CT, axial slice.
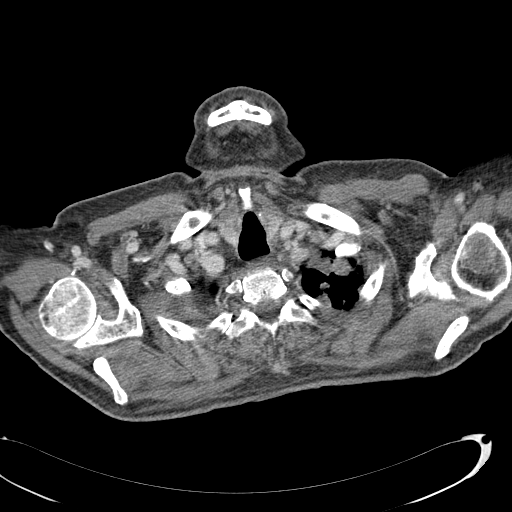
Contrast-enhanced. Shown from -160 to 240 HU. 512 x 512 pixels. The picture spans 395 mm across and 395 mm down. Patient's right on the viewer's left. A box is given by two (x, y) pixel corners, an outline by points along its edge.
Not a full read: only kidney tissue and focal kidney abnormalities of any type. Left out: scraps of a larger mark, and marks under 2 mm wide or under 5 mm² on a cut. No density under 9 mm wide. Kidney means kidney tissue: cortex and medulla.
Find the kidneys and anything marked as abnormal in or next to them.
No kidney is on this slice, which lies about 24 cm above the level of the kidneys.